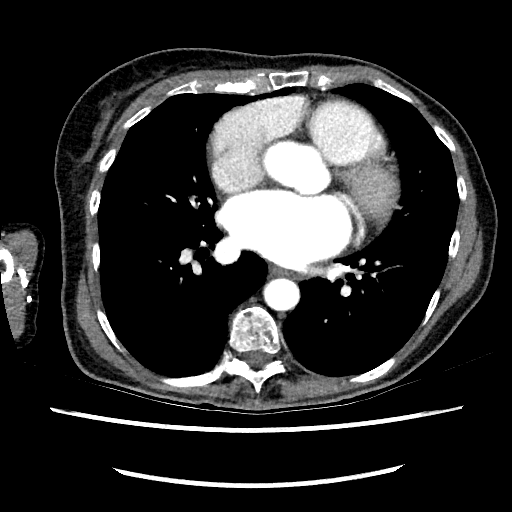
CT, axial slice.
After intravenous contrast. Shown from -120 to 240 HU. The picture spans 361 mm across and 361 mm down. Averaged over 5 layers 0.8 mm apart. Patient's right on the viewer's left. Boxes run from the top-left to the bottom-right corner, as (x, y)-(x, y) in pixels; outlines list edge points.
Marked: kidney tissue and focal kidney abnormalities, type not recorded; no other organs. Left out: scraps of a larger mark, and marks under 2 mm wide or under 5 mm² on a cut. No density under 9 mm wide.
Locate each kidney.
No kidney is on this slice, which lies about 7 cm above the level of the kidneys.
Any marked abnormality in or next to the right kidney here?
No.
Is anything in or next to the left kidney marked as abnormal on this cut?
No.